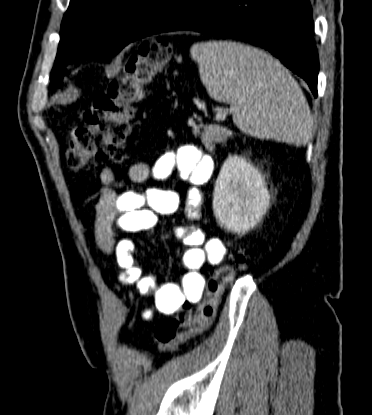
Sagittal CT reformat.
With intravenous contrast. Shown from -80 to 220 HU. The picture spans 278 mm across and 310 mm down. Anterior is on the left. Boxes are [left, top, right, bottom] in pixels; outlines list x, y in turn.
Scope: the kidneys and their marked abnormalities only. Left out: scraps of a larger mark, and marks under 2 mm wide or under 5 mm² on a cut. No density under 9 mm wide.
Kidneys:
The left renal parenchyma is at [210, 154, 271, 235].
No abnormality is recorded in the left kidney on this cut.